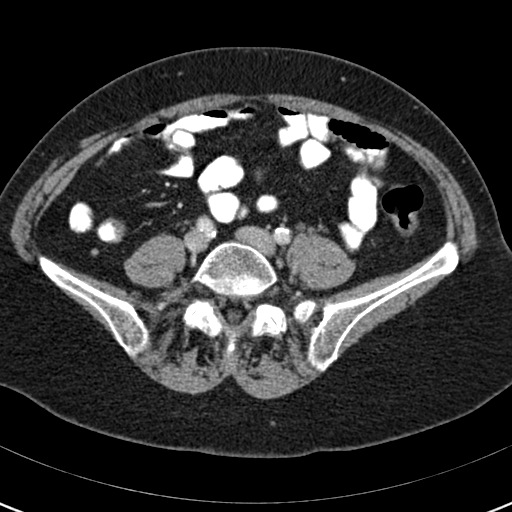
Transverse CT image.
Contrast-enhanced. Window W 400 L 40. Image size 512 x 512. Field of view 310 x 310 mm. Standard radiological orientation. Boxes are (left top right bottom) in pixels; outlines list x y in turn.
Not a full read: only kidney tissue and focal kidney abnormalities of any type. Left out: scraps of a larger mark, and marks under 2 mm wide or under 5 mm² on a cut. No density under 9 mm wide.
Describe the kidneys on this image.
No kidney is on this slice, which lies roughly 8 cm below the level of the kidneys.